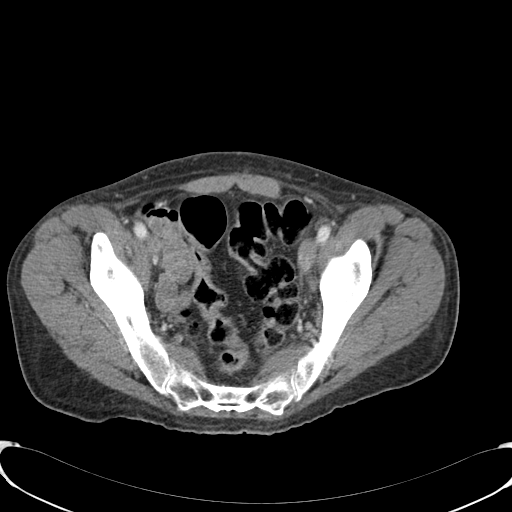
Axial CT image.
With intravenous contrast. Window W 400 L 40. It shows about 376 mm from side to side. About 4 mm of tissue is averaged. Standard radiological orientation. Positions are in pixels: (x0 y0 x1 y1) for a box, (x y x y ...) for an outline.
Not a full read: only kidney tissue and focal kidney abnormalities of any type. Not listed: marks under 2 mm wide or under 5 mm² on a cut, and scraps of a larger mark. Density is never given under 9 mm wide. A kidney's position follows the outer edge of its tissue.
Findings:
The slice lies below the level of the kidneys, by roughly 12 cm; no kidney tissue is cut.